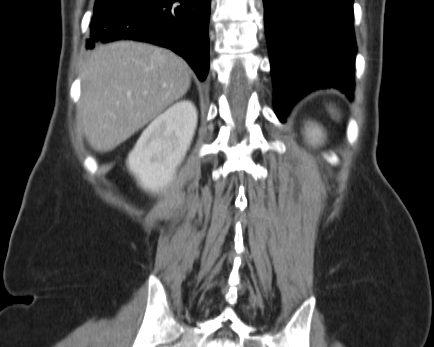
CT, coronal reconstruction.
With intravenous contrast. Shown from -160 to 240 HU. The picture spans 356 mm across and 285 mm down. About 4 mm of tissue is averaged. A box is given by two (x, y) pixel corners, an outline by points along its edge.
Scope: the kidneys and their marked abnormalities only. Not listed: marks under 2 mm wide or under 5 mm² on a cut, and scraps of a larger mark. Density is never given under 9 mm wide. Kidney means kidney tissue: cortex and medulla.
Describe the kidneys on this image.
Right kidney tissue: (126, 99)-(199, 196). The left renal parenchyma is at (306, 124)-(325, 146).
No focal abnormality is marked in either kidney on this image.